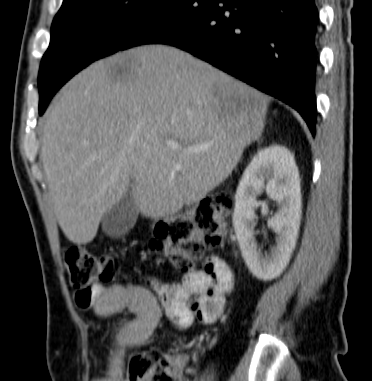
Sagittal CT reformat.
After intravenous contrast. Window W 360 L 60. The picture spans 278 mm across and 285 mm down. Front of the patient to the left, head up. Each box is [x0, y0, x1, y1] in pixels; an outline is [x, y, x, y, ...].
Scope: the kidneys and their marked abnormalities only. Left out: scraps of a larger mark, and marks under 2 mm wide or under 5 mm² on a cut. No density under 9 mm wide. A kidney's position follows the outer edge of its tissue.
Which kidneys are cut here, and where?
Right kidney tissue: outline [272, 145, 285, 146, 293, 153, 298, 170, 298, 177, 300, 179, 302, 195, 302, 215, 299, 226, 296, 250, 283, 272, 273, 281, 259, 281, 250, 272, 244, 260, 236, 236, 232, 217, 235, 209, 235, 195, 237, 192, 237, 187, 239, 185, 240, 178, 246, 166, 256, 152, 267, 146].
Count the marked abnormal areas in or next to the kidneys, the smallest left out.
None.
The right kidney shows no marked lesion here.